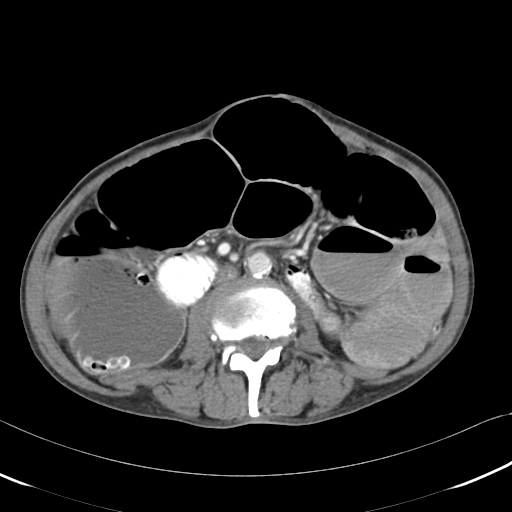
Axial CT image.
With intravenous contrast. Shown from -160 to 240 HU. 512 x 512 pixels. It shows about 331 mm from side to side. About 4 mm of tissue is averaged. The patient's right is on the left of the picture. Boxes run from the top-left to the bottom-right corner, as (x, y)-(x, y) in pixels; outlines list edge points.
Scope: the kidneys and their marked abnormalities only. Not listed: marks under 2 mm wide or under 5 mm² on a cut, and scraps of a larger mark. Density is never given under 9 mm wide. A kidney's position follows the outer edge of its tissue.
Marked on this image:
No kidney is on this slice, which lies less than 3 cm below the level of the kidneys.